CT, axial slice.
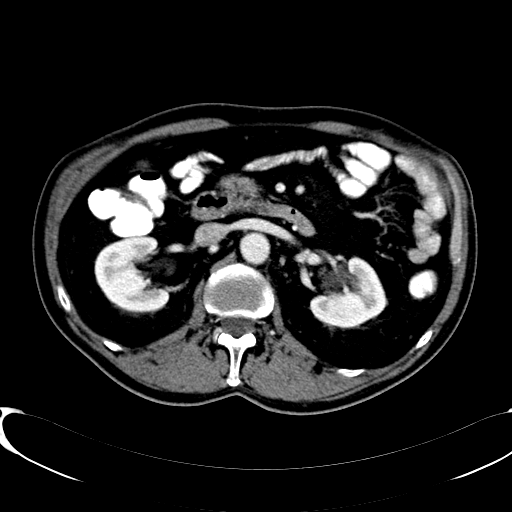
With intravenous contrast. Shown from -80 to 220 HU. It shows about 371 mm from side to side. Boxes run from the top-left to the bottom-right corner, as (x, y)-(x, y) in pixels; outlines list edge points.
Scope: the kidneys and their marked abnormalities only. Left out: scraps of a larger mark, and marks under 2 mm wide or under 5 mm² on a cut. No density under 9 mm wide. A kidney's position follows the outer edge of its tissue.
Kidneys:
Right kidney tissue: outline (136, 237) (153, 238) (156, 241) (157, 246) (155, 250) (147, 255) (138, 258) (133, 258) (129, 262) (129, 266) (144, 279) (150, 288) (162, 289) (168, 293) (167, 303) (163, 307) (149, 312) (125, 310) (113, 303) (107, 297) (99, 283) (97, 283) (94, 272) (96, 258) (103, 250) (108, 246) (117, 243) (117, 241) (121, 241) (126, 238), at the level of its mid portion. Left kidney tissue: outline (352, 258) (363, 259) (377, 273) (386, 298) (384, 311) (380, 315) (368, 320) (367, 322) (357, 327) (342, 328) (328, 326) (327, 324) (323, 323) (321, 320) (317, 319) (313, 315) (312, 310) (310, 309) (310, 303) (313, 298) (318, 297) (319, 295) (340, 295) (342, 293) (346, 293) (349, 290) (352, 291) (355, 289) (355, 288) (353, 287) (353, 280) (355, 279) (353, 279) (348, 269) (348, 261), cut through its mid portion.
No abnormality is recorded in either kidney on this cut.